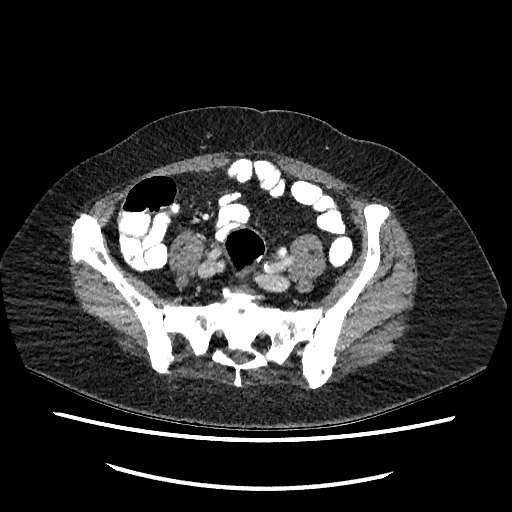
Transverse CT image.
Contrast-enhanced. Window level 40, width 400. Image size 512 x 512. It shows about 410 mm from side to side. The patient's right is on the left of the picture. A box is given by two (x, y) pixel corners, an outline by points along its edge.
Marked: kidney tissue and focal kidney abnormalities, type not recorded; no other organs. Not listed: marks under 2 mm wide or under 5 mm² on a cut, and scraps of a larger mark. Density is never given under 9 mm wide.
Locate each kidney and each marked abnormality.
No kidney is on this slice, which lies about 3 cm below the level of the kidneys.